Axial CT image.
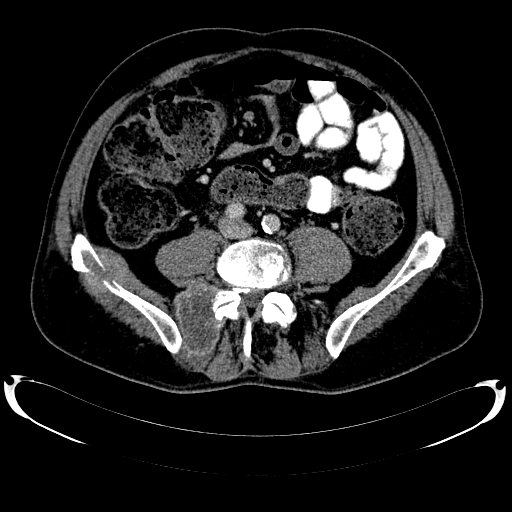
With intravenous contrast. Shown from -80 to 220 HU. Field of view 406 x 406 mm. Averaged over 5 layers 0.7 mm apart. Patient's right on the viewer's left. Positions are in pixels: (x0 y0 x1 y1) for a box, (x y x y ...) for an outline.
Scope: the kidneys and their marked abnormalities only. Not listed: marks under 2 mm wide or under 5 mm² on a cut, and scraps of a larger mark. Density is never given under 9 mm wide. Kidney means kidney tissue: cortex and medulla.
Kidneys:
The slice lies below the level of the kidneys, by about 3 cm; no kidney tissue is cut.